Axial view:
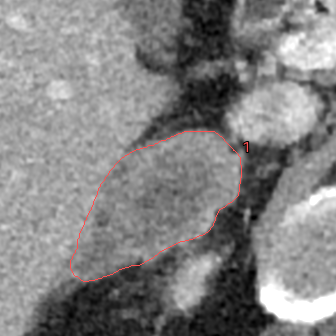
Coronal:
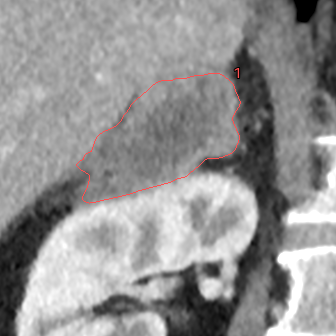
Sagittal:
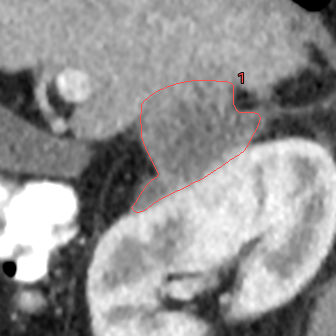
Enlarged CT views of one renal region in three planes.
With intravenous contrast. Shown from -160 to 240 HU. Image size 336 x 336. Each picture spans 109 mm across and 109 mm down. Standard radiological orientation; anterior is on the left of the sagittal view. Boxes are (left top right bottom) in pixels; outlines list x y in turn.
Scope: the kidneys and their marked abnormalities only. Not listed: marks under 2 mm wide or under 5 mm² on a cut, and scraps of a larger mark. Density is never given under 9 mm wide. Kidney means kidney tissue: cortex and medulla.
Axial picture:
The right renal parenchyma is at (167 250 213 307).
1. 6.5 x 3.5 cm mass next to the right kidney, probably adrenal; attenuation near 45 HU.
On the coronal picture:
Right kidney tissue: outline (198 173 209 173 231 178 239 182 252 196 256 209 255 232 240 256 224 264 189 261 168 270 122 283 107 289 92 308 93 315 114 320 137 312 155 313 163 320 165 335 17 335 17 319 27 290 29 276 37 256 57 225 64 218 73 211 94 202 162 185) (partly outside the picture).
1. 6.0 x 3.2 cm mass next to the right kidney, probably adrenal.
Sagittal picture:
Right kidney tissue: outline (285 138 315 142 332 157 335 166 335 233 319 270 306 288 292 301 268 313 249 317 236 315 233 306 239 280 245 266 259 245 259 239 253 236 246 239 229 259 220 261 203 270 167 275 149 283 149 298 159 312 174 316 185 315 199 321 205 328 205 335 95 335 88 300 87 278 94 250 106 233 120 219 134 217 139 211 197 181 233 156 252 147).
1. Mass next to the right kidney, 5.1 x 3.5 cm, probably adrenal.
The mass at (70 131 242 282) (axial), (76 73 241 204) (coronal) and (131 80 261 213) (sagittal) is one and the same: next to the right kidney, transverse 54 mm, AP 48 mm, craniocaudal 42 mm, probably adrenal.